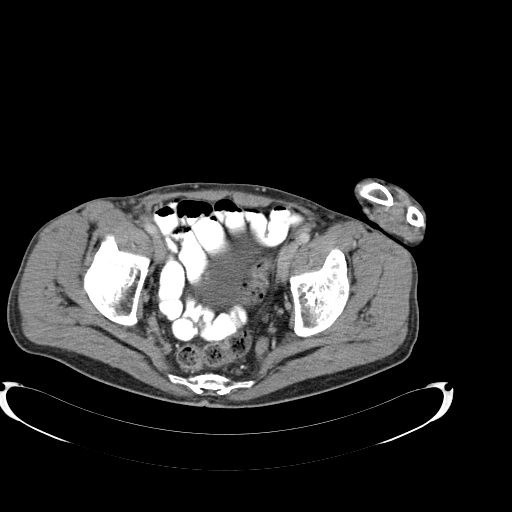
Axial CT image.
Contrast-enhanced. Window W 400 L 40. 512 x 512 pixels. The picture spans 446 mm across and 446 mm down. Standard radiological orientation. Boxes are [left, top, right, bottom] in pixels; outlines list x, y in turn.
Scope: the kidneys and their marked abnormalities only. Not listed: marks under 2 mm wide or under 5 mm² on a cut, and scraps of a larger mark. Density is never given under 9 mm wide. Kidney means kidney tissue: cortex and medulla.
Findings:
The slice lies below the level of the kidneys, by roughly 13 cm; no kidney tissue is cut.